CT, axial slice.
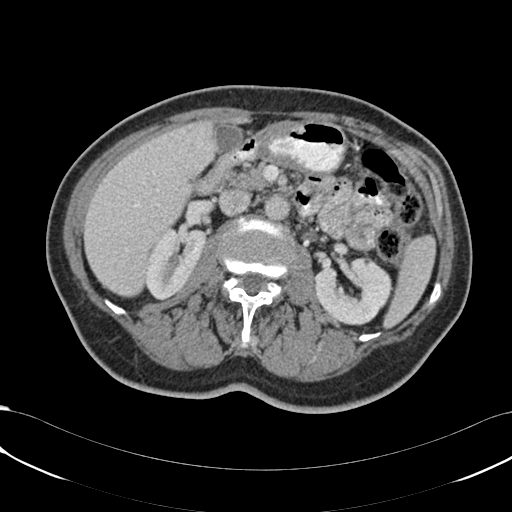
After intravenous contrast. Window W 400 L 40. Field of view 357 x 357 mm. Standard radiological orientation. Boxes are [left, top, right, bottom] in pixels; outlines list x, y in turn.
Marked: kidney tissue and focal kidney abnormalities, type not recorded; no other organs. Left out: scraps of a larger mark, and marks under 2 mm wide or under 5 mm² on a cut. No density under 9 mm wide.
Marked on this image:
Right kidney tissue: [143, 227, 207, 302], cut through its upper third. Left kidney [315, 258, 394, 326].
Focal lesion of the left kidney, at [363, 257, 372, 266]; smaller than 5 mm in this plane.
The right kidney shows no marked focal lesion here.